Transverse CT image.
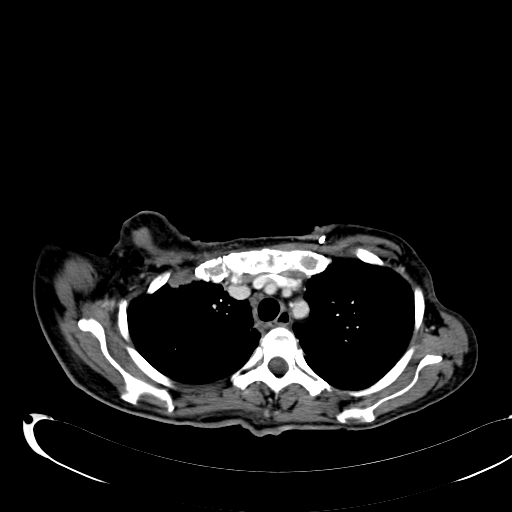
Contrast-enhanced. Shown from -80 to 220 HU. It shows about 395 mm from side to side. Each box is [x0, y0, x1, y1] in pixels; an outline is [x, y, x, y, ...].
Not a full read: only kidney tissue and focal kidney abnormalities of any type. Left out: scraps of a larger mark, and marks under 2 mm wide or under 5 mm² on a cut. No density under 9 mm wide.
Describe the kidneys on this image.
No kidney is on this slice, which lies roughly 17 cm above the level of the kidneys.